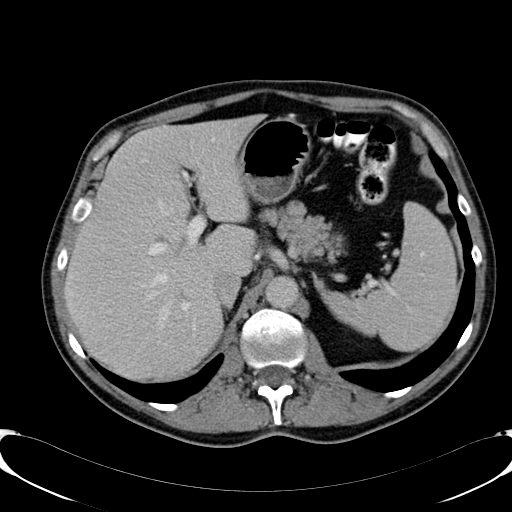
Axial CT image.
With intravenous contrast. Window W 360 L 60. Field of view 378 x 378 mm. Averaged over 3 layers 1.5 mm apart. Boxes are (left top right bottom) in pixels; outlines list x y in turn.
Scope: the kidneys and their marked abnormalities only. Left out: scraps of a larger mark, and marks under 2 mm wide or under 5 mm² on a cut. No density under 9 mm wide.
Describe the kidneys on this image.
This slice is less than 3 cm above the level of the kidney and shows no kidney.